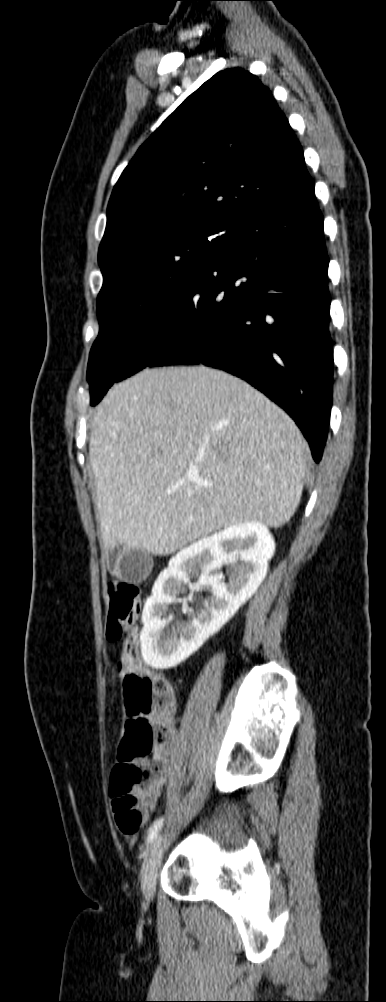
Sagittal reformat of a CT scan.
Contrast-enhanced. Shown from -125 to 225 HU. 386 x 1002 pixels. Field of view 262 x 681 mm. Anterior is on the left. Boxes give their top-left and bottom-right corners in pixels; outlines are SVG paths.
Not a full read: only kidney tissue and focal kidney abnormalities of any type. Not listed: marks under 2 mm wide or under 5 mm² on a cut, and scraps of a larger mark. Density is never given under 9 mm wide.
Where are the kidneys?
Right kidney tissue: x1=138 y1=521 x2=278 y2=671.
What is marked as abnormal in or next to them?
No focal abnormality is recorded in the right kidney on this cut.